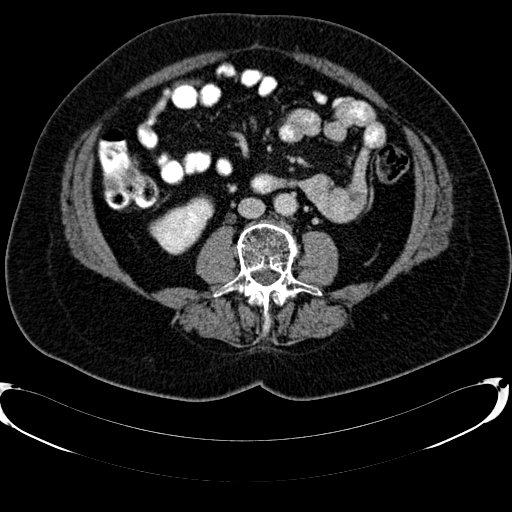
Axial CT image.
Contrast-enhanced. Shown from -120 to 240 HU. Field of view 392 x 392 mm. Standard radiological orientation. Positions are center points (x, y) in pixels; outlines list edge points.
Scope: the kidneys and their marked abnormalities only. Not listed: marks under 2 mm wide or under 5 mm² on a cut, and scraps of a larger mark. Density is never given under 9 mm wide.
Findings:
Right kidney tissue: outline (199, 197) (206, 197) (212, 202) (213, 213) (212, 216) (206, 222) (204, 229) (200, 233) (199, 238) (196, 240) (195, 243) (187, 249) (185, 249) (183, 252) (172, 253) (167, 251) (164, 247) (162, 247) (162, 245) (159, 243) (158, 239) (154, 235) (153, 225) (159, 219) (164, 217) (167, 213) (169, 213) (171, 210) (181, 208) (182, 206) (187, 205) (189, 202) (198, 199), at the level of its lower pole. The left kidney is not seen on this cut.
No focal lesion is recorded in the right kidney on this cut.